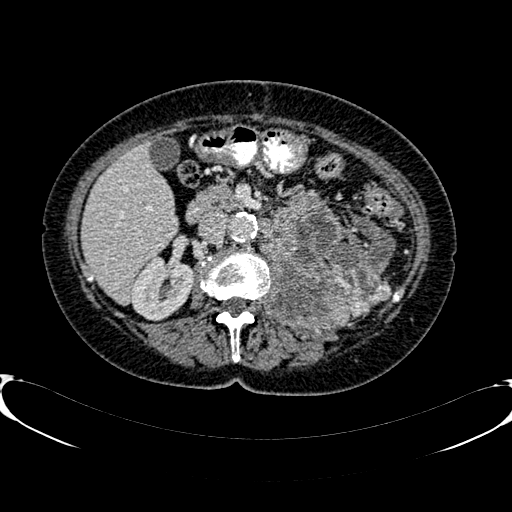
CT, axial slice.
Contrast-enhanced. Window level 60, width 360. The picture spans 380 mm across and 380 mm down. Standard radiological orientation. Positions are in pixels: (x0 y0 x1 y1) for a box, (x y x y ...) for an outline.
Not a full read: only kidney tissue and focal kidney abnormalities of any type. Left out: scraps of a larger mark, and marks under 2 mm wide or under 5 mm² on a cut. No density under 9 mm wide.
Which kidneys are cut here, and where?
Right kidney (129 255 196 323), cut through its upper third. The left renal fossa holds no kidney.
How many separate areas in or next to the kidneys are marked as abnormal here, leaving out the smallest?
None.
No focal lesion is recorded in the right kidney on this cut.